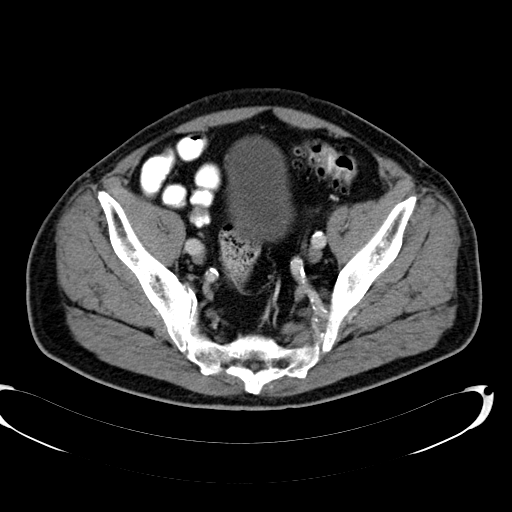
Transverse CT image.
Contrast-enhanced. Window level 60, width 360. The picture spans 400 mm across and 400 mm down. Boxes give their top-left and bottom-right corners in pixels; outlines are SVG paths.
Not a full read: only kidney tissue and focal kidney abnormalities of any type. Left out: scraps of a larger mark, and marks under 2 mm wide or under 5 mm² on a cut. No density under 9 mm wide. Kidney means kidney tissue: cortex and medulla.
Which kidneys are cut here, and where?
The slice lies below the level of the kidney, by about 11 cm; no kidney tissue is cut.
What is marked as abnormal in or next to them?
None.